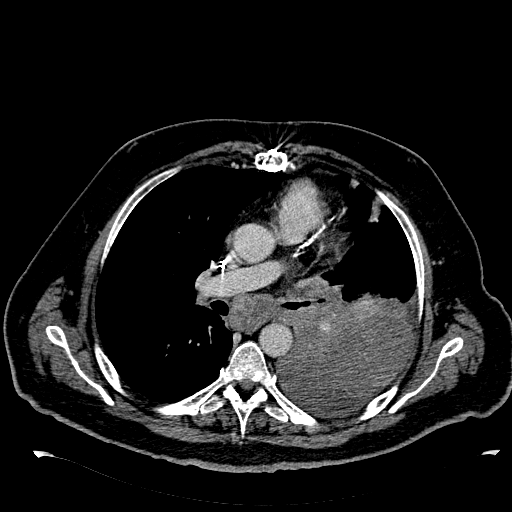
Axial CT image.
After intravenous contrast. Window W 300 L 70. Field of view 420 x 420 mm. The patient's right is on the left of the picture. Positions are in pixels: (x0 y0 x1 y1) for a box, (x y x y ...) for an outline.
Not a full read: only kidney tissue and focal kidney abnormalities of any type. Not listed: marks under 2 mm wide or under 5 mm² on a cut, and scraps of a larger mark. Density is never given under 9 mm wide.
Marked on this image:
This slice is roughly 16 cm above the level of the kidneys and shows no kidney.